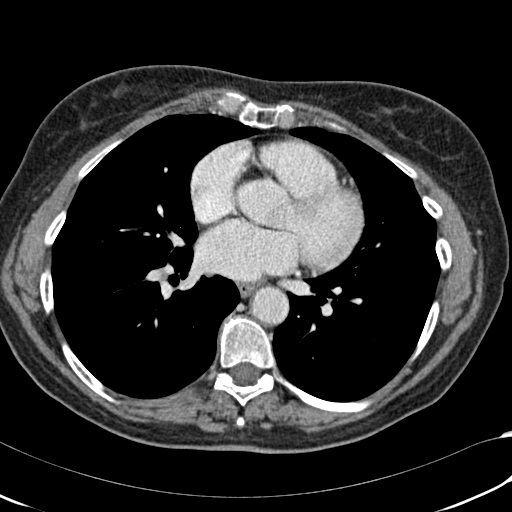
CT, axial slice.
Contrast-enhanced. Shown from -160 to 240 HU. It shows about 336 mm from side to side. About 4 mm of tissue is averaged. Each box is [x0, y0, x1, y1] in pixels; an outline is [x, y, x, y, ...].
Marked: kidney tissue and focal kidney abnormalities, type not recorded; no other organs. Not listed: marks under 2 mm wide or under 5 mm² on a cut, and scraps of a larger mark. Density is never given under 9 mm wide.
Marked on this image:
No kidney is on this slice, which lies about 11 cm above the level of the kidneys.